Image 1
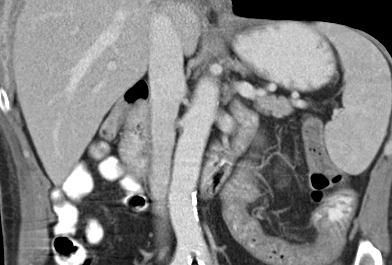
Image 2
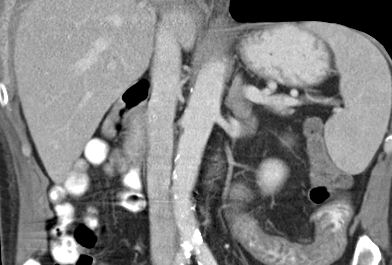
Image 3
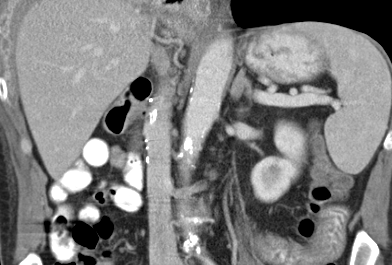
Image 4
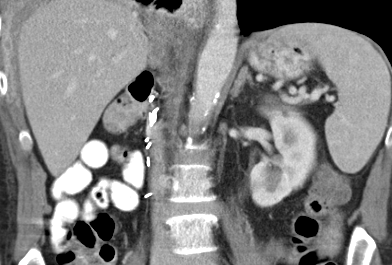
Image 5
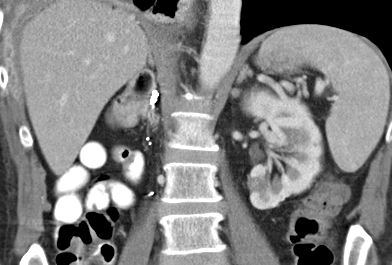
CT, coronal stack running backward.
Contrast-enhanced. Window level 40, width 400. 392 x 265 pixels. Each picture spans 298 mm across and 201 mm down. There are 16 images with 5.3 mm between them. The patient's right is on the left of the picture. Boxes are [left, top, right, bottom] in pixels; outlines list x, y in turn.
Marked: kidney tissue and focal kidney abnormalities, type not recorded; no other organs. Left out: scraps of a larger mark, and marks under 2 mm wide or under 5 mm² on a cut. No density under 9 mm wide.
Left kidney: first seen on image 2. On image 5, left kidney outline [255, 91, 266, 91, 277, 97, 282, 96, 292, 98, 305, 105, 319, 129, 323, 148, 321, 169, 313, 180, 310, 187, 298, 195, 292, 195, 288, 197, 276, 207, 266, 210, 260, 210, 252, 204, 250, 199, 250, 192, 257, 192, 262, 196, 266, 191, 266, 182, 262, 176, 249, 176, 256, 165, 262, 164, 266, 167, 270, 179, 279, 177, 281, 175, 281, 172, 285, 170, 287, 167, 289, 154, 277, 145, 276, 135, 265, 120, 262, 118, 252, 117, 245, 111, 245, 99, 248, 95]. Lesion of the left kidney, anterior middle third, 5 by 4 mm, on image 4 at [282, 111, 288, 117]. The left kidney has a lesion of 6 by 4 mm, anterolateral part, at the junction of the lower third and middle third, seen on image 5, [313, 142, 319, 147]. Another lesion on the left continues beyond image 5.
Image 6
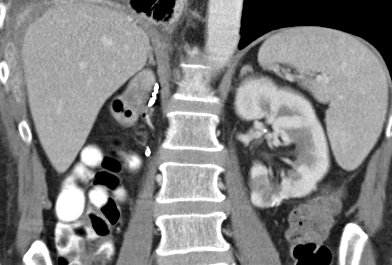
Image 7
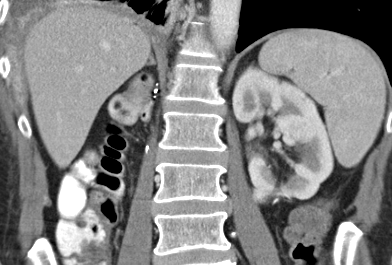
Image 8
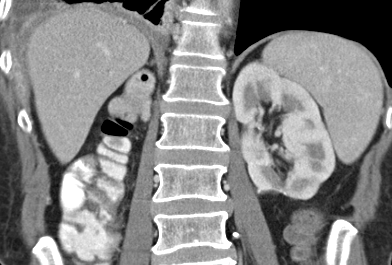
Image 8: left kidney [231, 60, 338, 202]. 18 by 15 mm lesion of the left kidney, medial lower third, seen from image 4 to 6; on image 5 it is at [246, 174, 268, 197]; average density 65 HU, darker than the nearby kidney tissue (about 135 HU).
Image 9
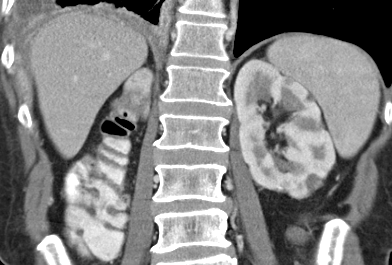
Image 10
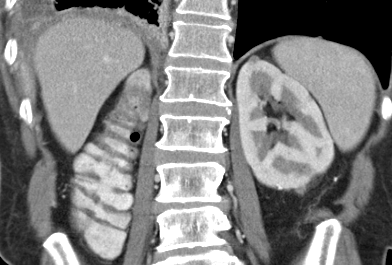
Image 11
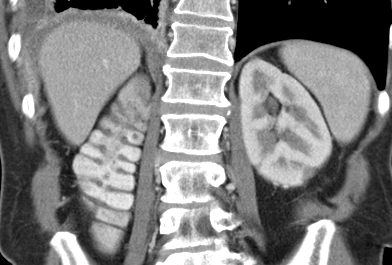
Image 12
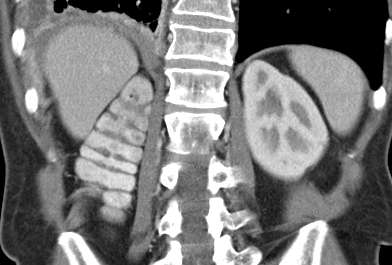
Image 11: left kidney outline [257, 57, 277, 67, 283, 73, 293, 77, 305, 88, 317, 104, 327, 125, 327, 129, 330, 133, 330, 155, 319, 169, 304, 168, 303, 174, 308, 177, 299, 186, 286, 188, 274, 184, 260, 174, 252, 164, 247, 153, 242, 126, 240, 76, 245, 64, 248, 61, 251, 61]. The left kidney has a lesion of 6 by 5 mm, lateral part, at the junction of the middle third and upper third, on image 9 at [305, 94, 314, 103]. Lesion of the left kidney, lateral upper third, 5 by 4 mm, on image 9 at [285, 78, 294, 85]. The left kidney has a lesion of 12 by 10 mm, posterolateral lower third, on images 9 to 10, widest on image 9 at [304, 173, 320, 191]; about 35 HU inside, hypodense to the adjacent parenchyma (140 HU). Lesion of the left kidney, upper third, 6 by 5 mm, seen on image 10, [249, 55, 259, 64]. Lesion of the left kidney, posterolateral lower third, 11 by 8 mm, on images 10 to 11, widest on image 11 at [302, 166, 317, 177].
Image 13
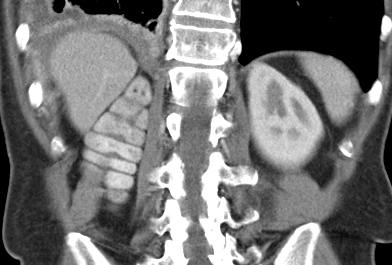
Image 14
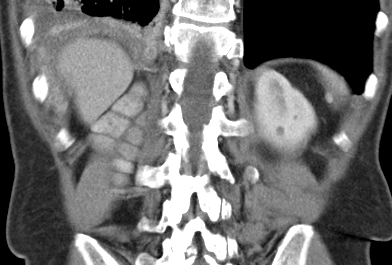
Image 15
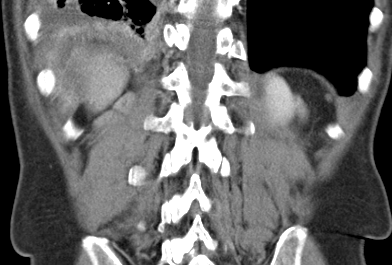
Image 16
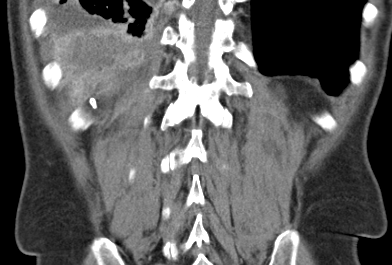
On image 13, left kidney [246, 60, 325, 170]. Lesion of the left kidney, posterior middle third, 5 by 4 mm, seen on image 14, [276, 128, 285, 134]. The left kidney ends on image 15.
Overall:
There is no right kidney.
The left kidney measures about 12 cm from pole to pole (tissue volume about 230 mL), with nine marked lesions seen on these images.